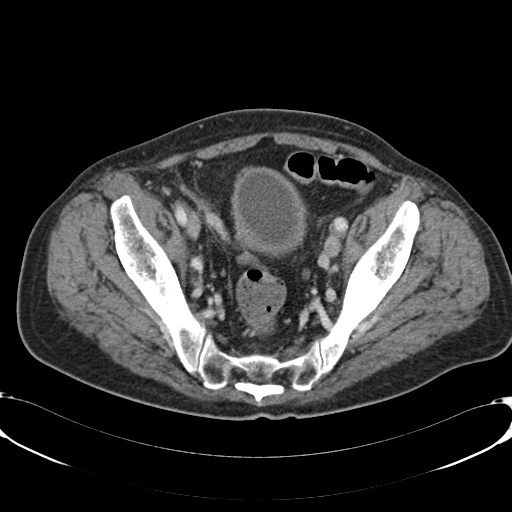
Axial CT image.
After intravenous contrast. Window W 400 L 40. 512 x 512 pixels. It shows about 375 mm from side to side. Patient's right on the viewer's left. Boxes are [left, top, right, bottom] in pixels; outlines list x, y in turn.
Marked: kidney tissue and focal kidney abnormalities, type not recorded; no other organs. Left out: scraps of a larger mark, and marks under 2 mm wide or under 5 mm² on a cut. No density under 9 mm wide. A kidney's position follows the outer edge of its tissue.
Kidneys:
The slice lies below the level of the kidneys, by about 13 cm; no kidney tissue is cut.